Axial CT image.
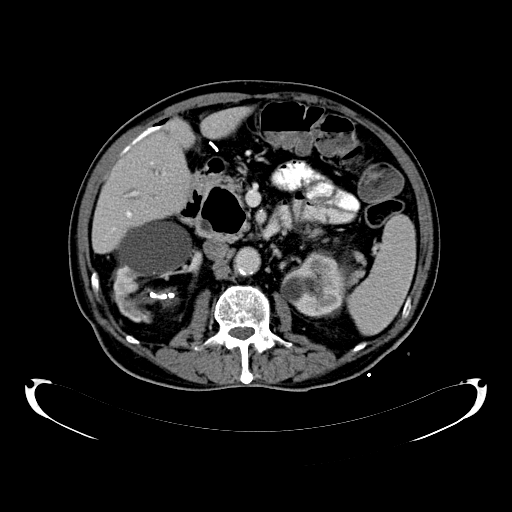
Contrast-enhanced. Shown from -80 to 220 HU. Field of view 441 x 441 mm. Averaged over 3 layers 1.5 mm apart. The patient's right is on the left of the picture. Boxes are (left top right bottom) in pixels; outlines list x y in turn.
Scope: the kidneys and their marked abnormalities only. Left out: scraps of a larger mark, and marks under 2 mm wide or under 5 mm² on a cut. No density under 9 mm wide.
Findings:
Right kidney tissue: outline (119 263 122 263 135 272 143 274 136 280 138 283 137 288 132 292 132 297 139 308 148 309 153 313 153 320 151 322 134 322 119 312 113 298 113 272 114 270 117 270). Left kidney tissue: outline (318 252 326 252 338 263 344 281 344 290 340 305 336 310 332 311 332 316 308 317 299 313 289 301 297 301 303 295 305 291 305 286 303 281 297 277 291 277 285 282 283 286 281 283 289 271 300 268 301 264 302 265 310 255), cut through its upper pole.
[{"finding": "lesion", "kidney": "right", "size": "67 mm", "density": "about 15 HU inside, near water density", "location": "outline (154 221 170 221 178 224 188 231 192 238 191 251 185 262 180 267 169 272 147 275 134 272 119 261 116 256 117 246 120 240 131 229)"},
{"finding": "lesion", "kidney": "right", "notes": "only its edge is cut here", "location": "(124 306 132 313)"},
{"finding": "lesion", "kidney": "left", "site": "medial part", "size": "22 mm", "density": "about 10 HU inside, lower than the kidney tissue beside it (about 85 HU)", "location": "(280 276 306 302)"},
{"finding": "lesion", "kidney": "left", "notes": "seen only at its margin on this cut", "location": "(310 259 322 274)"}]